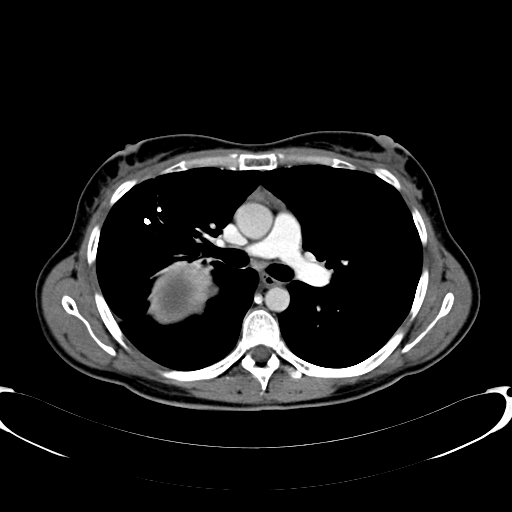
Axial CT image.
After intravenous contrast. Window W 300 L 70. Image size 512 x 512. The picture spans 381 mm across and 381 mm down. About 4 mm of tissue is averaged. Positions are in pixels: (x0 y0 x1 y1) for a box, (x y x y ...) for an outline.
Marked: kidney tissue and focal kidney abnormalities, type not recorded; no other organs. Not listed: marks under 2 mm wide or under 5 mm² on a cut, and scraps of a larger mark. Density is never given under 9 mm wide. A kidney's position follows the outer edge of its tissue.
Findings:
This slice is roughly 15 cm above the level of the kidneys and shows no kidney.